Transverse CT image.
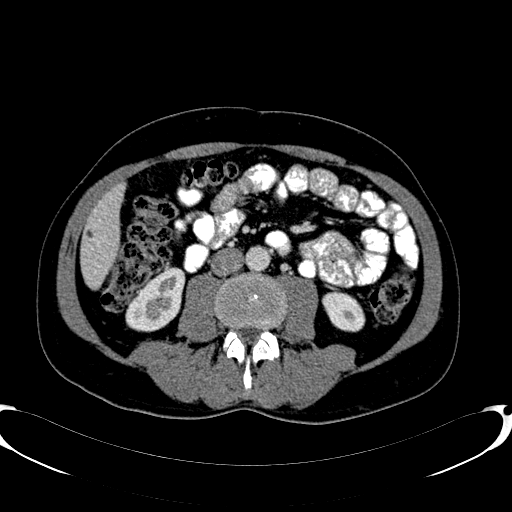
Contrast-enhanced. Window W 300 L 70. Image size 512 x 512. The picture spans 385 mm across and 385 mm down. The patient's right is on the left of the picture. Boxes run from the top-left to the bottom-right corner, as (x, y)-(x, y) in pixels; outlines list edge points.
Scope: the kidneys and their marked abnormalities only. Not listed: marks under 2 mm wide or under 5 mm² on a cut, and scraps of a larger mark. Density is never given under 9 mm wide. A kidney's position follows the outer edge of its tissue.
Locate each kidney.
The right renal parenchyma is at (124, 266)-(187, 334), cut through its lower pole. The left renal parenchyma is at (320, 291)-(368, 333), cut through its lower pole.
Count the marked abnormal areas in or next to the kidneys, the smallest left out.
None.
No focal abnormality is marked in either kidney on this image.